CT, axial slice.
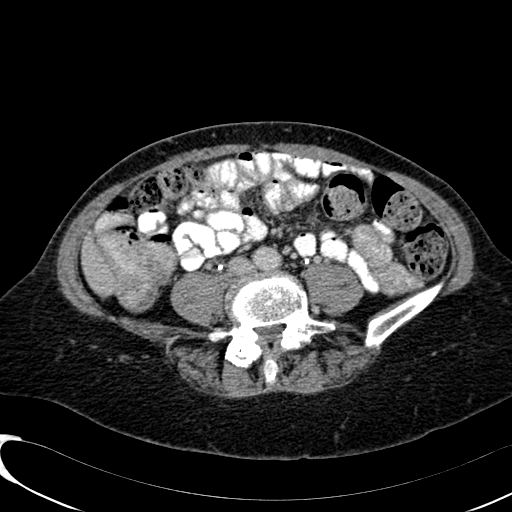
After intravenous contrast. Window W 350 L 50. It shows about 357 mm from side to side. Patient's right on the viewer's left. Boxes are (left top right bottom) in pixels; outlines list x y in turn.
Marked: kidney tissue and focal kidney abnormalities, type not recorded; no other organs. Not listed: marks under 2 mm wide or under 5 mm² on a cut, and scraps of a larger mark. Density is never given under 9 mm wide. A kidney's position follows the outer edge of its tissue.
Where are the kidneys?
This slice is about 3 cm below the level of the kidneys and shows no kidney.
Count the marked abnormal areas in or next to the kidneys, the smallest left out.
None.